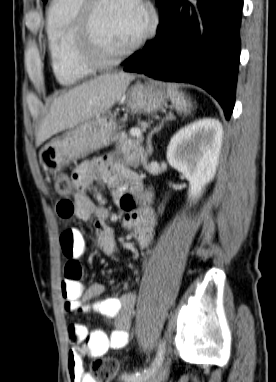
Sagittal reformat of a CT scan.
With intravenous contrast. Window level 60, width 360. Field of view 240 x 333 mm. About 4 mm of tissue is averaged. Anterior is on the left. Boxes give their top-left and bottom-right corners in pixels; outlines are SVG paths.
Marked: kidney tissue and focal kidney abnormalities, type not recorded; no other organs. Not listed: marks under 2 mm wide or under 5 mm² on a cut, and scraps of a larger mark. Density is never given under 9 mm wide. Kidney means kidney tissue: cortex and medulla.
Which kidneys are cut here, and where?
Left kidney tissue: outline M200 117H215L219 119L223 123L225 134L220 153L221 156L217 163L214 179L207 187L203 189L204 194L200 195L195 201L189 202L187 201L189 198L188 188L190 183L183 174L177 172L169 164L166 157L167 145L176 132Z.
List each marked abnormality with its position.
The left kidney shows no marked lesion here.